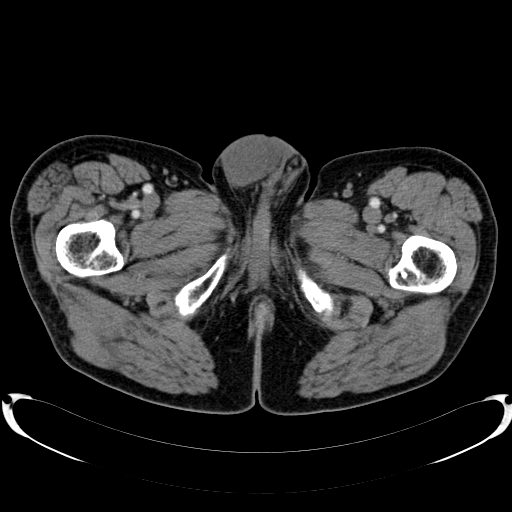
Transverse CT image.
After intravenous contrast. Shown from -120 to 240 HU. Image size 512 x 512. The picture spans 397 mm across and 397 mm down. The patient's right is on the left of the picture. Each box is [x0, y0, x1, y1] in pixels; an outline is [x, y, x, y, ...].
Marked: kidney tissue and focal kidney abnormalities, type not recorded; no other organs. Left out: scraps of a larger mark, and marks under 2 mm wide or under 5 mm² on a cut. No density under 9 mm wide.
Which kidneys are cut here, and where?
This slice is about 23 cm below the level of the kidneys and shows no kidney.
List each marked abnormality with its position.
None.